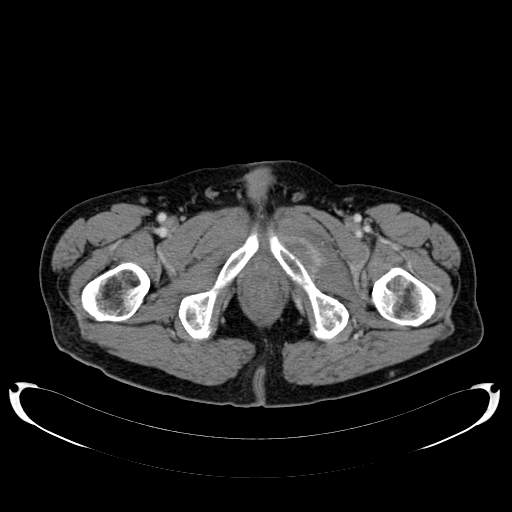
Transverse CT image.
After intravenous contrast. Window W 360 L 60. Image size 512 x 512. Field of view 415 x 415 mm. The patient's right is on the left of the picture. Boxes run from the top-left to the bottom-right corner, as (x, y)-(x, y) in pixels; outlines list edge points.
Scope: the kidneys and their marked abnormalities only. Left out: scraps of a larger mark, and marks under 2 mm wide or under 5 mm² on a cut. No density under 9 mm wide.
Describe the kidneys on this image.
No kidney is on this slice, which lies roughly 23 cm below the level of the kidneys.